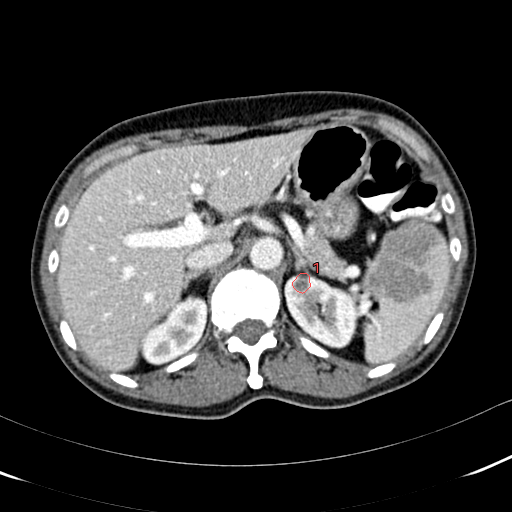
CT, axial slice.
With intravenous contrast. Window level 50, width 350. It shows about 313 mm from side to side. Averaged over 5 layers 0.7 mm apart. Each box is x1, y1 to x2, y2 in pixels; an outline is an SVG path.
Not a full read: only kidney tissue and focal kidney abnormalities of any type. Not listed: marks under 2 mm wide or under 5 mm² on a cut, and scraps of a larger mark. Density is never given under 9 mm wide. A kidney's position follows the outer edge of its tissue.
Right kidney tissue: outline M187 299H197L201 302L204 300L207 305L206 327L200 340L190 350L183 355L179 356L178 358L171 360L170 362H167L164 365H152L143 356L142 346L144 340L154 329L165 320L169 314L182 301Z, at the level of its upper pole. Left kidney tissue: outline M293 276H297L298 279L294 283V285L300 291L302 292L309 286L308 278L309 276H314L318 280L327 283L331 288H334L335 290L344 291L351 298L355 299V302L357 303V312L355 313V316L357 317V326L355 327V332L353 333L352 339L343 348H334L322 344L318 340L314 339L310 334L304 331L299 326V323L294 319L293 315L291 314L287 306L286 295L284 293L286 283Z, at the level of its upper pole.
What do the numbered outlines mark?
1. The left kidney has a focal abnormality of 10 x 9 mm, anteromedial part.